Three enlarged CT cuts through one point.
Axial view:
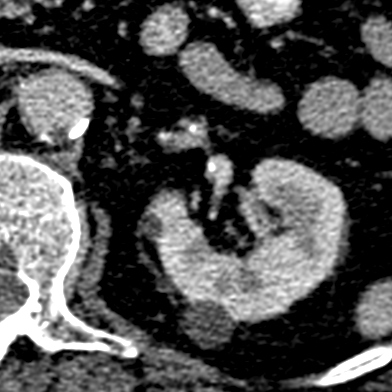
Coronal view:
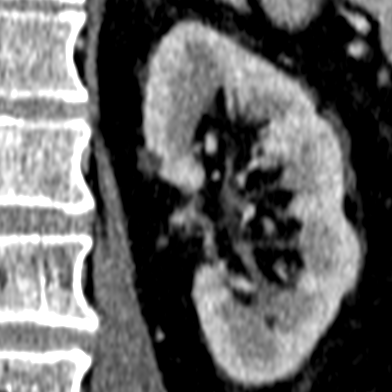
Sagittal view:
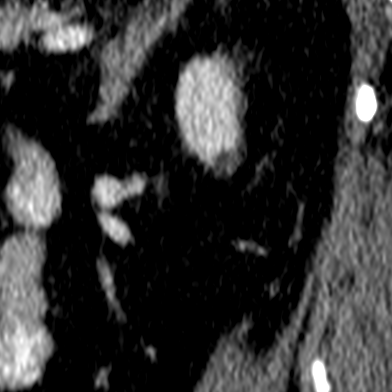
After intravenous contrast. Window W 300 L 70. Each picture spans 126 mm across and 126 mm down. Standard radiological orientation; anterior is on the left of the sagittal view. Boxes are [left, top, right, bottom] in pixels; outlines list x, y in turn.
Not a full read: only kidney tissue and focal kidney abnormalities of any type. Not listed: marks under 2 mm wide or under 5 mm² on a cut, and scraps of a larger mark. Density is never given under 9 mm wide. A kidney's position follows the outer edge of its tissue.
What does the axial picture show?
Left kidney tissue: outline [263, 158, 283, 158, 286, 163, 295, 163, 312, 171, 317, 171, 321, 178, 332, 181, 338, 187, 341, 198, 345, 199, 346, 202, 346, 239, 345, 242, 341, 244, 340, 255, 335, 268, 328, 272, 328, 277, 317, 290, 307, 298, 302, 301, 297, 301, 291, 309, 286, 309, 278, 314, 271, 314, 268, 319, 263, 319, 258, 322, 237, 323, 233, 310, 221, 301, 217, 299, 196, 299, 188, 301, 177, 290, 174, 282, 167, 277, 167, 273, 162, 265, 162, 258, 160, 255, 157, 255, 155, 241, 162, 235, 164, 221, 160, 219, 155, 212, 149, 211, 149, 202, 157, 192, 163, 191, 166, 186, 182, 187, 182, 189, 190, 195, 192, 216, 195, 223, 202, 228, 210, 248, 230, 255, 247, 255, 253, 252, 257, 245, 262, 245, 272, 240, 277, 232, 276, 216, 267, 209, 254, 206, 249, 199, 251, 169, 260, 163], cut through its middle third.
[{"finding": "lesion", "kidney": "left", "site": "medial part", "size": "9 x 9 mm", "location": "outline [147, 212, 156, 212, 159, 215, 159, 217, 164, 220, 164, 227, 162, 229, 162, 236, 159, 237, 156, 240, 150, 240, 146, 236, 142, 237, 139, 232, 139, 227, 136, 223, 137, 220, 141, 218, 141, 216, 143, 214, 145, 214]"},
{"finding": "lesion", "kidney": "left", "site": "posteromedial part", "size": "19 x 17 mm", "density": "attenuation near 15 HU, lower than the kidney tissue beside it (about 125 HU)", "location": "outline [195, 299, 218, 299, 233, 309, 236, 315, 236, 328, 225, 347, 218, 350, 207, 350, 177, 328, 177, 323, 185, 309, 185, 304]"}]
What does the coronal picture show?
The left renal parenchyma is at [141, 14, 366, 391].
[{"finding": "lesion", "kidney": "left", "site": "medial part", "size": "9 x 7 mm", "location": "outline [140, 152, 156, 152, 160, 156, 163, 162, 163, 167, 158, 174, 148, 175, 144, 171, 139, 169, 137, 161, 137, 154]"}]
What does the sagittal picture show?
The left renal parenchyma is at [173, 55, 244, 168].
[{"finding": "lesion", "kidney": "left", "size": "9 x 8 mm", "location": "outline [219, 152, 230, 152, 232, 153, 235, 159, 239, 163, 238, 168, 231, 175, 220, 175, 212, 169, 212, 162, 215, 156]"}]
Axial [134, 210, 166, 242], coronal [135, 150, 165, 177] and sagittal [210, 150, 241, 177] show the same lesion: left kidney, medial part, at the junction of the middle third and upper third, transverse 9 mm, AP 9 mm, craniocaudal 7 mm.